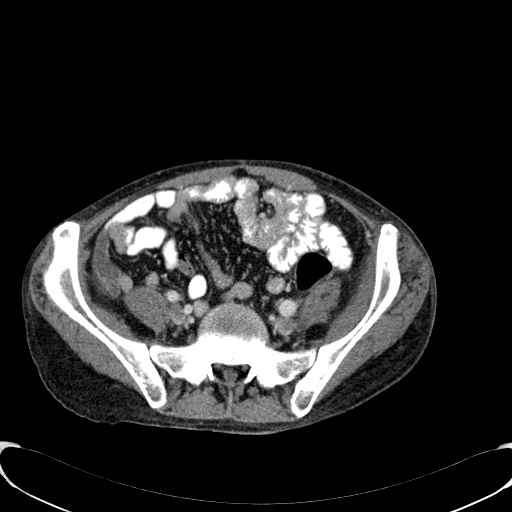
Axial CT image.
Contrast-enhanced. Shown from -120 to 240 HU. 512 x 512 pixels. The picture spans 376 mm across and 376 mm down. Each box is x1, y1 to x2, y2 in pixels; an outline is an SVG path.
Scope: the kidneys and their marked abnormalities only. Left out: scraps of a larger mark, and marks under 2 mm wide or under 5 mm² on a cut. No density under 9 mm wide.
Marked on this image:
This slice is roughly 7 cm below the level of the kidneys and shows no kidney.